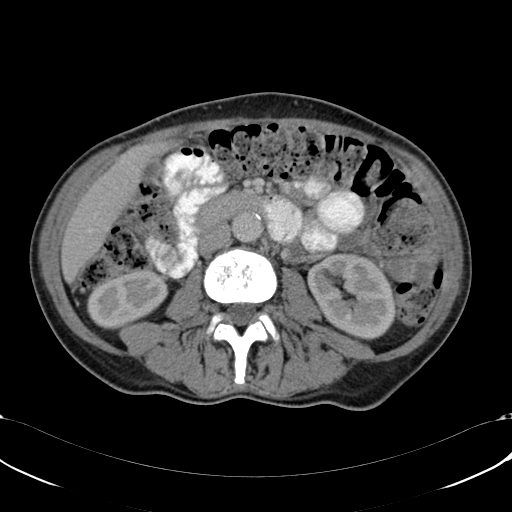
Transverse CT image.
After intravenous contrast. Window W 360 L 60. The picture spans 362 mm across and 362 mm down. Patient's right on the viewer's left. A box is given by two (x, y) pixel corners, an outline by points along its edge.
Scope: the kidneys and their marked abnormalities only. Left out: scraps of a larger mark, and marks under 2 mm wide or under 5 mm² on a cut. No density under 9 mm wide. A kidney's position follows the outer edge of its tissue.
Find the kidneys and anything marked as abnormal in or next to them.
The right renal parenchyma is at (86, 270)-(170, 330), cut through its lower pole. The left renal parenchyma is at (305, 252)-(396, 341), cut through its lower pole.
Lesion of the left kidney, at (321, 268)-(337, 282); seen only at its margin on this cut.
No lesion is recorded in the right kidney on this cut.